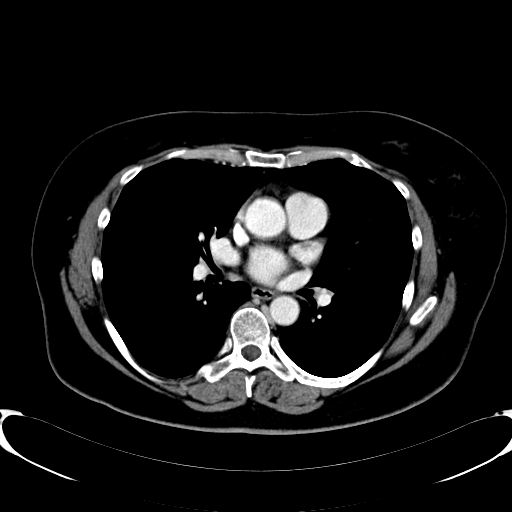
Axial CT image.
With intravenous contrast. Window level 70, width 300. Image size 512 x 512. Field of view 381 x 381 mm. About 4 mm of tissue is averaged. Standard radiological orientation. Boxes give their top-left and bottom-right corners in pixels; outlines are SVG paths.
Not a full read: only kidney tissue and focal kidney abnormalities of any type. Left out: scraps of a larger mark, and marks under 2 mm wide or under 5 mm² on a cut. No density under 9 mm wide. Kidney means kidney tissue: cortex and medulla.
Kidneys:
This slice is roughly 14 cm above the level of the kidneys and shows no kidney.